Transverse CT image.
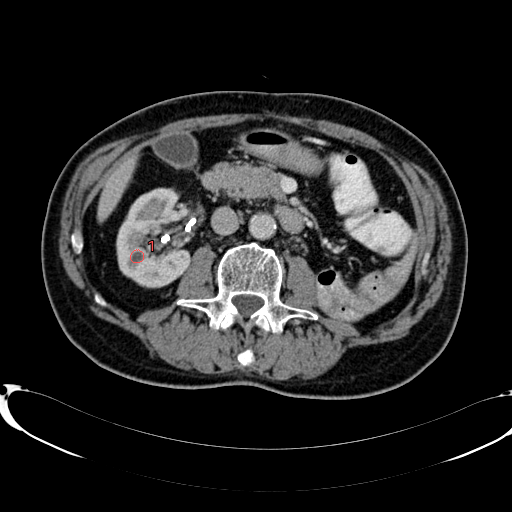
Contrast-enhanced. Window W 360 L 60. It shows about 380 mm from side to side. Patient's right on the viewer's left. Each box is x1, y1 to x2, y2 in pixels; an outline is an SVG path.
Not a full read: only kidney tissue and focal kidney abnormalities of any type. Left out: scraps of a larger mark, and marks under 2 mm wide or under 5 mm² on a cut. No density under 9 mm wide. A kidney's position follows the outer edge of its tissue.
Right kidney tissue: outline M156 189L174 190L176 193H178L179 198L172 212L161 218L152 227L150 233L144 239L143 244H141L140 246L150 253L151 256H155L157 259L166 255L168 252L173 251L174 249H183L184 251L189 252L190 264L181 276H179L177 279L173 280L166 286L143 287L131 278H128L121 271L117 259L116 241L121 225L124 223L125 218L128 215L129 209L131 208L136 199L141 195L149 193L150 191Z, cut through its interpolar region. There is no left kidney.
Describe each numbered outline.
1. Lesion of the right kidney, posterolateral part, 8 x 8 mm.